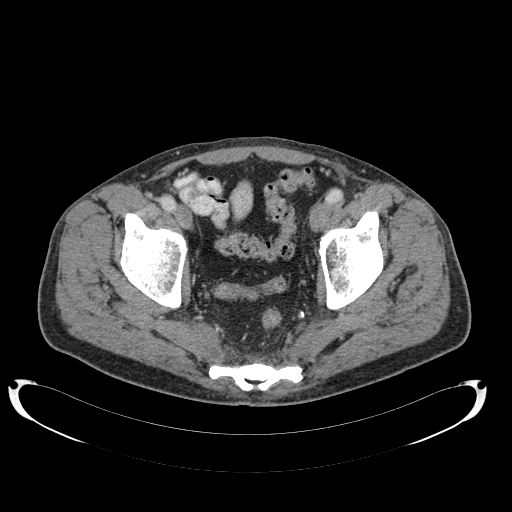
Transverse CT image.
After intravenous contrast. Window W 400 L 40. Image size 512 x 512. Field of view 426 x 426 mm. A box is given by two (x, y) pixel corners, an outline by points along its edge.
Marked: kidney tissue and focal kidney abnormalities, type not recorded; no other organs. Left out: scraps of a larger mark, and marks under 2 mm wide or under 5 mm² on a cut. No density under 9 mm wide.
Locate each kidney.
No kidney is on this slice, which lies about 13 cm below the level of the kidneys.
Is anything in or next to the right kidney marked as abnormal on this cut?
No.
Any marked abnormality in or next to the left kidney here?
No.